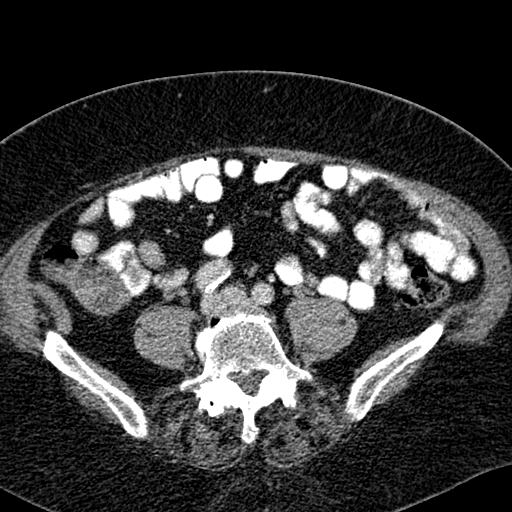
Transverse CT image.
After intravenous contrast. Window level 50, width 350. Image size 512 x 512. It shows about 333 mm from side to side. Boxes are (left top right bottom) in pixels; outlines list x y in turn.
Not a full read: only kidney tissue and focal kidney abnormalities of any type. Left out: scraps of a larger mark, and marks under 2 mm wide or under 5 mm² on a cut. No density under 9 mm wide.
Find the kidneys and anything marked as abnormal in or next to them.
No kidney is on this slice, which lies about 3 cm below the level of the kidneys.